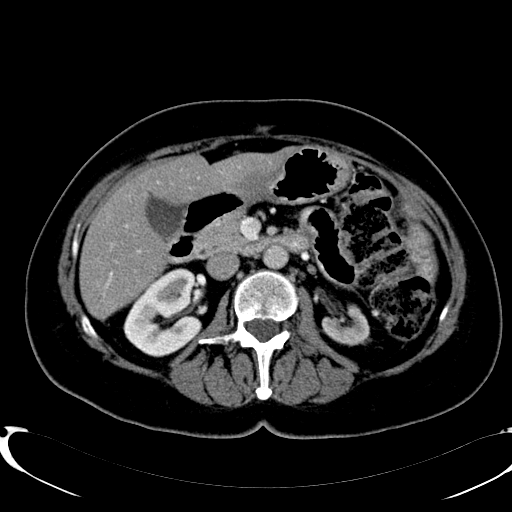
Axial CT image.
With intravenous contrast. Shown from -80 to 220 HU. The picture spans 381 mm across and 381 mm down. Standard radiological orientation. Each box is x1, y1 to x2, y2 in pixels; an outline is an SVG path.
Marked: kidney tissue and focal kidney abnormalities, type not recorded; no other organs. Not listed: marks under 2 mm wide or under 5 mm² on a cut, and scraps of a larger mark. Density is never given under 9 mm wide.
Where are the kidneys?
Right kidney tissue: x1=122 y1=267 x2=202 y2=358, at the level of its interpolar region. Left kidney x1=320 y1=302 x2=372 y2=347.
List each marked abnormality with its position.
No abnormality is recorded in either kidney on this cut.